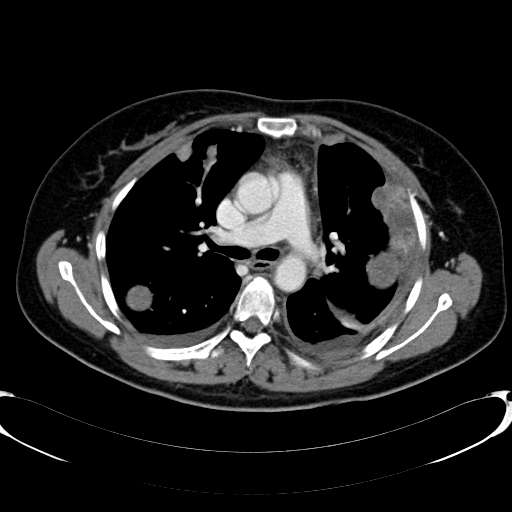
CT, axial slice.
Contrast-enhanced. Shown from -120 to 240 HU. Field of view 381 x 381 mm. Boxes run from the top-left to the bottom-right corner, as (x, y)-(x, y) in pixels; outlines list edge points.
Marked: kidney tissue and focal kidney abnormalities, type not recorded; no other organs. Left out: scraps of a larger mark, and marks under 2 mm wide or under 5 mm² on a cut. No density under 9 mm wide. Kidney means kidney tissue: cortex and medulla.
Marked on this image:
No kidney is on this slice, which lies roughly 13 cm above the level of the kidneys.